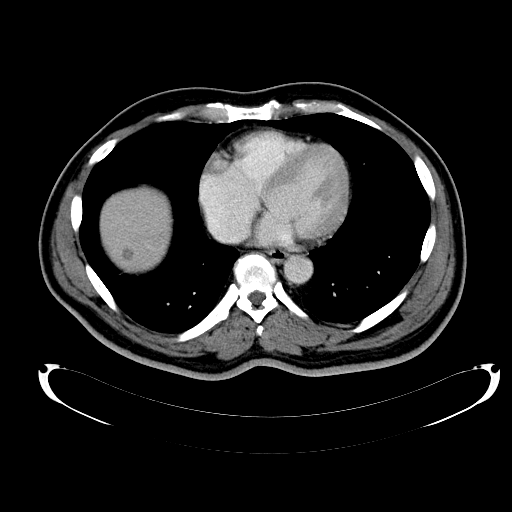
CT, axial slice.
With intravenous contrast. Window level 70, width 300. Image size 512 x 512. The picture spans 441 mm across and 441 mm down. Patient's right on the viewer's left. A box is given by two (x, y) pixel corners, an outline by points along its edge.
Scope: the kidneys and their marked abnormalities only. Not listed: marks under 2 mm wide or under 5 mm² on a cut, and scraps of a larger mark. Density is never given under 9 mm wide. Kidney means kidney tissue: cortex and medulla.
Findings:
The slice lies above the level of the kidneys, by about 8 cm; no kidney tissue is cut.